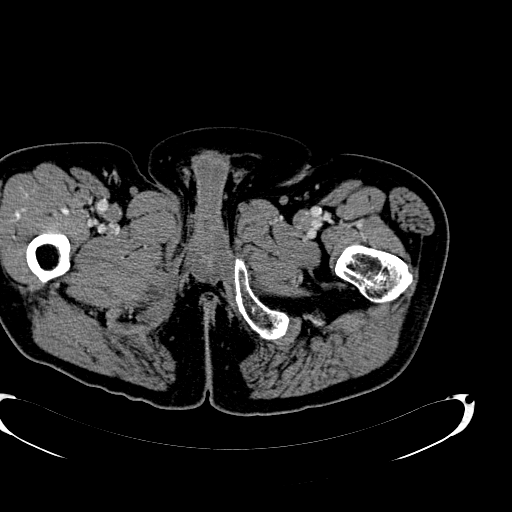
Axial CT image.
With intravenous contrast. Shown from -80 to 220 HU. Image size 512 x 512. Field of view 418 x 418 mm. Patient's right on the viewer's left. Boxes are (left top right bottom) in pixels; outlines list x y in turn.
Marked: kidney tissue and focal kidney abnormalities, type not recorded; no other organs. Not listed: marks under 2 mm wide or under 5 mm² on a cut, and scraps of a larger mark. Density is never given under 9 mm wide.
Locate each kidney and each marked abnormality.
No kidney is on this slice, which lies roughly 21 cm below the level of the kidneys.